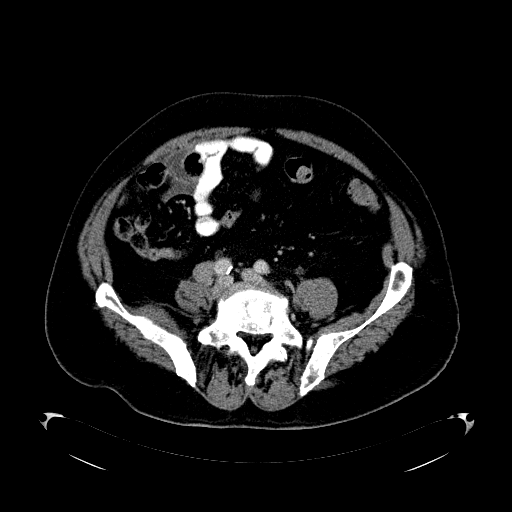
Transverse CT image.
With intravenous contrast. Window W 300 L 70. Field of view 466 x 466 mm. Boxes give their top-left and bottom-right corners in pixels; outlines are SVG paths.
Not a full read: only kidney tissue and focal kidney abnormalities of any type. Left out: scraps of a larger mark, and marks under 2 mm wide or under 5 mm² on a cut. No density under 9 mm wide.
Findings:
This slice is about 8 cm below the level of the kidneys and shows no kidney.